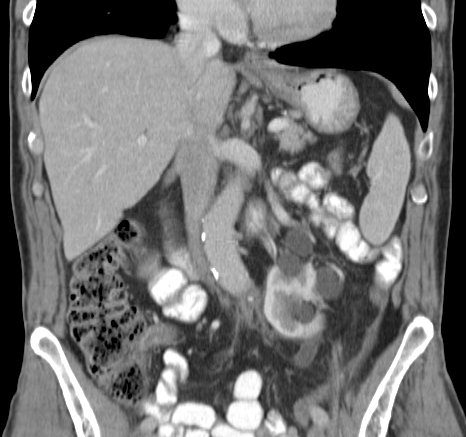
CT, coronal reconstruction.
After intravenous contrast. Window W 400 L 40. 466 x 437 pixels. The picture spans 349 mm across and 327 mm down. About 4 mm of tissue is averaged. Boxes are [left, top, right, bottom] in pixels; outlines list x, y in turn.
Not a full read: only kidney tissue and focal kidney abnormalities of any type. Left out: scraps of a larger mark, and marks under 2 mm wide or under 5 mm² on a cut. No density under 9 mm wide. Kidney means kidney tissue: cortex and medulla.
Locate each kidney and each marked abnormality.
The right renal parenchyma is at [141, 257, 160, 275]. The left renal parenchyma is at [261, 261, 325, 344].
No abnormality is recorded in either kidney on this cut.